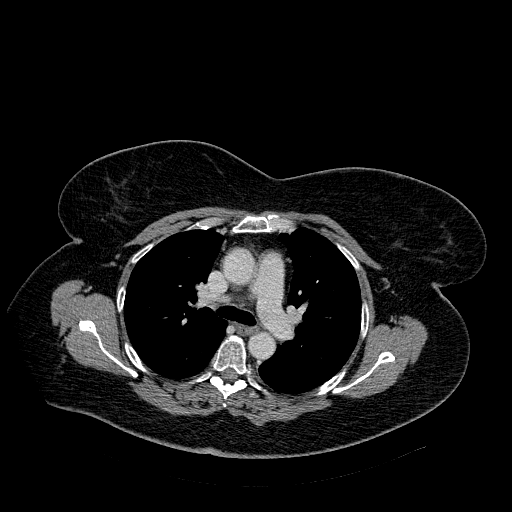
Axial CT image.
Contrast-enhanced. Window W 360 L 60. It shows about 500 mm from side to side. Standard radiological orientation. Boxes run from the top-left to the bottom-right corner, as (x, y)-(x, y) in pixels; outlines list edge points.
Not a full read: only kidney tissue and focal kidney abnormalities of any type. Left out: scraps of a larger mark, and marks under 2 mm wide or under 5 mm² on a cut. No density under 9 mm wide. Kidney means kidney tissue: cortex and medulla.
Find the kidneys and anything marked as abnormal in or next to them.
No kidney is on this slice, which lies roughly 17 cm above the level of the kidneys.